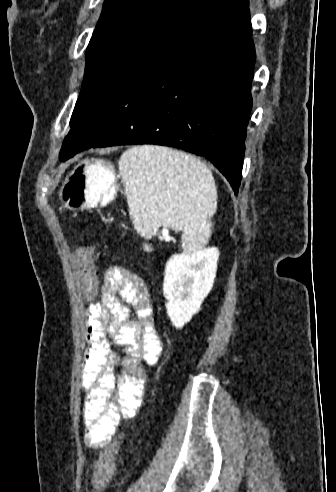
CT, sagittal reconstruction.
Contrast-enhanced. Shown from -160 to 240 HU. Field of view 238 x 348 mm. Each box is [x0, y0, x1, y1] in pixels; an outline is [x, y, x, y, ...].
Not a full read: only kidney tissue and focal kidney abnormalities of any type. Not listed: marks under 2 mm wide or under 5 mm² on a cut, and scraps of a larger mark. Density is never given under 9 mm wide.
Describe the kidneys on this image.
Left kidney tissue: [162, 246, 220, 329].
No focal abnormality is recorded in the left kidney on this cut.